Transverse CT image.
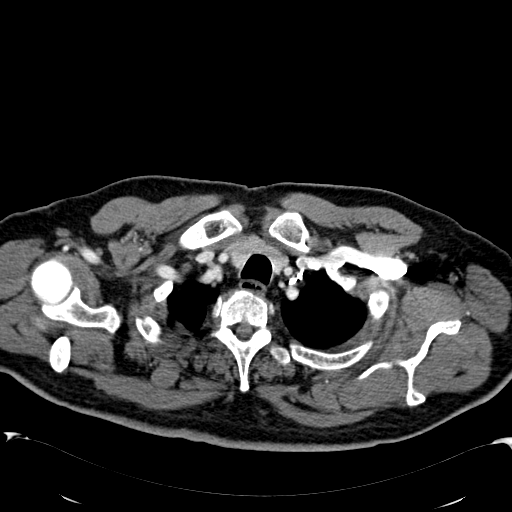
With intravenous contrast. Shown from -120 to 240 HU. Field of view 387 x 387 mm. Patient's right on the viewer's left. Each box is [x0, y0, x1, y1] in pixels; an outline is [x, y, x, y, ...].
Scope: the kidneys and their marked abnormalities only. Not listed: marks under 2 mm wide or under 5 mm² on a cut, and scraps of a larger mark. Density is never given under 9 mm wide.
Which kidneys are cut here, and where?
This slice is about 24 cm above the level of the kidneys and shows no kidney.
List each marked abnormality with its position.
None.